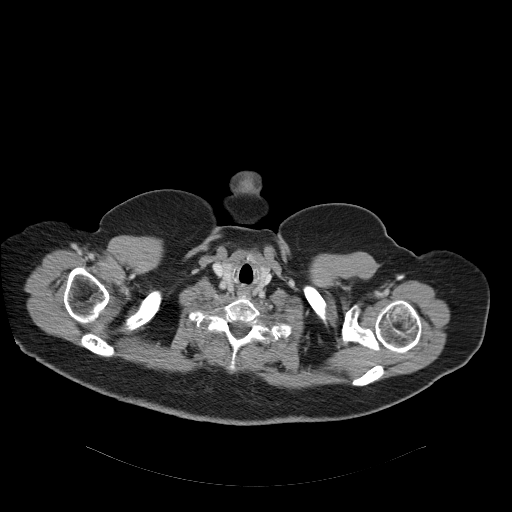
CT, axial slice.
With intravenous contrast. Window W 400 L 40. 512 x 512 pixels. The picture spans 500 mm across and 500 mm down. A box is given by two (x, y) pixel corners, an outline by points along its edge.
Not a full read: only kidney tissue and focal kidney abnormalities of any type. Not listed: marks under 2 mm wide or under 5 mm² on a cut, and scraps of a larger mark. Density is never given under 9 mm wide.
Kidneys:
The slice lies above the level of the kidneys, by about 26 cm; no kidney tissue is cut.